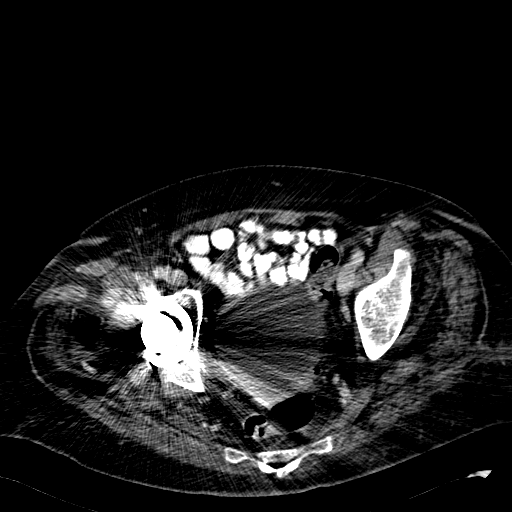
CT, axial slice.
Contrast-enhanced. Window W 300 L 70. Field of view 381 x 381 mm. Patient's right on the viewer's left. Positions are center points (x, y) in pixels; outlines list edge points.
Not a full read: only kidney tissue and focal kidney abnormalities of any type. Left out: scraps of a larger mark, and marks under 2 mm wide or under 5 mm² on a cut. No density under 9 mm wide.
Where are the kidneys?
The slice lies below the level of the kidneys, by about 12 cm; no kidney tissue is cut.
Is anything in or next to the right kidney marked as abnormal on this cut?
No.
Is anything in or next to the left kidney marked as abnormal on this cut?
No.